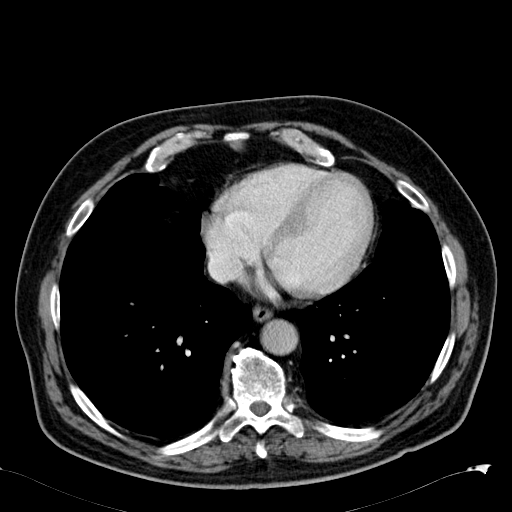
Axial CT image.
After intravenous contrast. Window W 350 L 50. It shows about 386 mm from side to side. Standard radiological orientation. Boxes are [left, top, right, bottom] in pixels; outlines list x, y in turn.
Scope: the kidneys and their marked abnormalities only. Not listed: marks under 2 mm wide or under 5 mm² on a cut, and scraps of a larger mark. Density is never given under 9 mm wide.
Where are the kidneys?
The slice lies above the level of the kidney, by roughly 11 cm; no kidney tissue is cut.
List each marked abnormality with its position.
None.